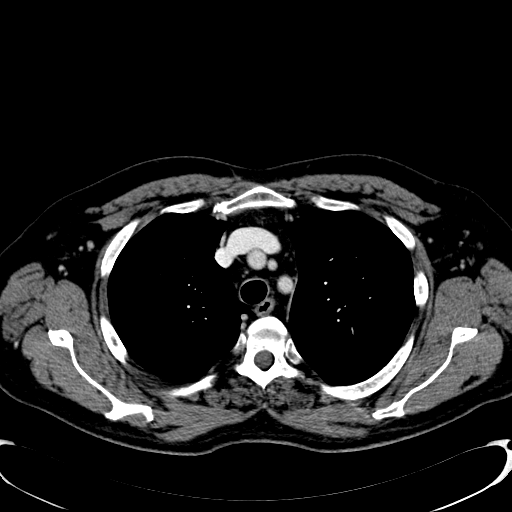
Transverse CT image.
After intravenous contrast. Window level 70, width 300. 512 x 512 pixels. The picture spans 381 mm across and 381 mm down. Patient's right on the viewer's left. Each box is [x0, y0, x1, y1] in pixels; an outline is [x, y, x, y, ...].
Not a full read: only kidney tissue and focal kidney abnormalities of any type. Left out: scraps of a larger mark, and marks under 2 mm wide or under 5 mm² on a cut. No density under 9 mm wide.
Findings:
The slice lies above the level of the kidneys, by roughly 24 cm; no kidney tissue is cut.